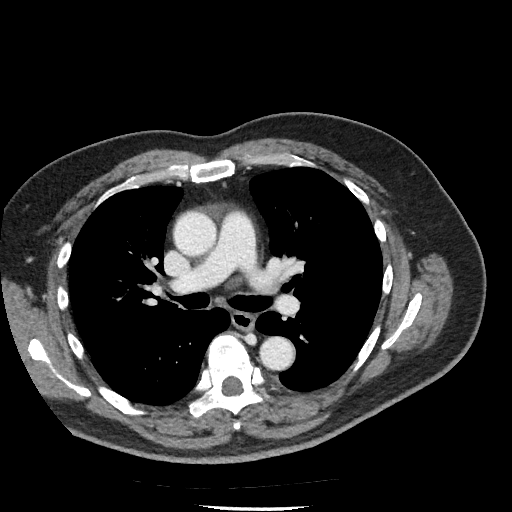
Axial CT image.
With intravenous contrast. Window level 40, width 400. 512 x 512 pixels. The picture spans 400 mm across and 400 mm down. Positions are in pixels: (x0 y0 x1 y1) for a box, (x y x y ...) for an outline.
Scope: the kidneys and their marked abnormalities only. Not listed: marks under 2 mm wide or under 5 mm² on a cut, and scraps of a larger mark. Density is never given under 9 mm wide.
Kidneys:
No kidney is on this slice, which lies roughly 13 cm above the level of the kidney.